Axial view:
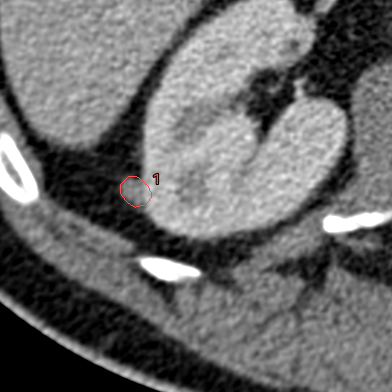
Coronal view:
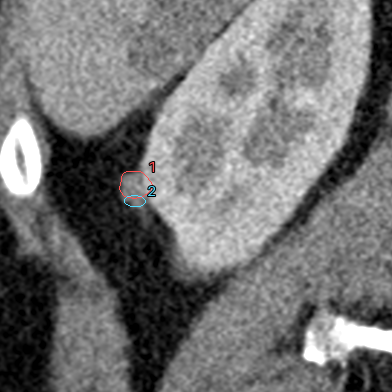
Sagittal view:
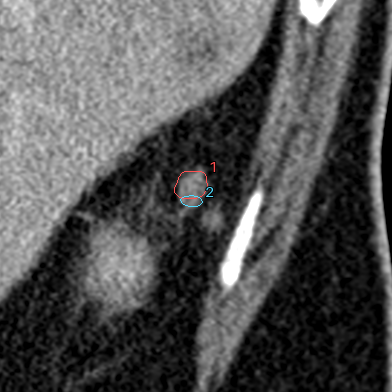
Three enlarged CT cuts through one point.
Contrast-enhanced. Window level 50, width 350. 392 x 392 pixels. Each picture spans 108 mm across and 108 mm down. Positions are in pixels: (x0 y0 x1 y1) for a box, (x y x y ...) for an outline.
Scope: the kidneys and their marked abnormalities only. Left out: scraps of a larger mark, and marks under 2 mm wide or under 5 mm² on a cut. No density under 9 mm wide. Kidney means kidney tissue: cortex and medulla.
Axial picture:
The right renal parenchyma is at (137 0 352 244), cut through its interpolar region.
1. 8 by 7 mm focal lesion of the right kidney, posterolateral part.
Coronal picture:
The right renal parenchyma is at (137 0 377 269).
1. 8 by 7 mm focal lesion of the right kidney, lateral part.
2. Right renal focal lesion, marked on only a few slices.
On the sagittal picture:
Right kidney tissue: (74 230 161 308).
1. 9 by 8 mm focal lesion of the right kidney, on this cut it lies apart from the kidney tissue, which it reaches on other slices.
2. Right renal focal lesion, separate from the kidney tissue on this cut, joined to it elsewhere; drawn on only a few slices.
Axial (120 176 152 208), coronal (119 171 153 199) and sagittal (174 171 208 199) show the same focal lesion: right kidney, posterolateral interpolar region, 8 x 8 x 7 mm (transverse x AP x craniocaudal).